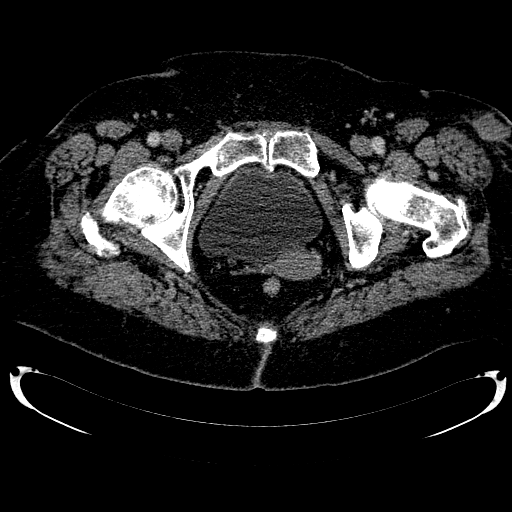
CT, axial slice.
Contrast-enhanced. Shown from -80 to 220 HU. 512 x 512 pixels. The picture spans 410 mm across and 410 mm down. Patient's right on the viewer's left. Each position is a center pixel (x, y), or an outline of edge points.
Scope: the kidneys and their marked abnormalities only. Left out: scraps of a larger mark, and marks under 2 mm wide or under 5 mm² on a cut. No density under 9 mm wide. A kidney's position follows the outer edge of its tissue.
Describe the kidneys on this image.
No kidney is on this slice, which lies about 17 cm below the level of the kidney.